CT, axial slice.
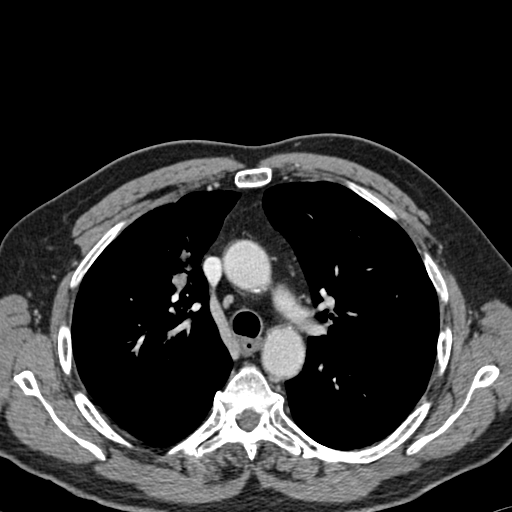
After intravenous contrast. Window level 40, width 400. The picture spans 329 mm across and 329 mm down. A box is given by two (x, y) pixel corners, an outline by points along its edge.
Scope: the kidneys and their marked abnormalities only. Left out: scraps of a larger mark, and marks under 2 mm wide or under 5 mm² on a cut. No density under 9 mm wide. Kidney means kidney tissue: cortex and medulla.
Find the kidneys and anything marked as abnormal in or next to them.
This slice is about 15 cm above the level of the kidneys and shows no kidney.